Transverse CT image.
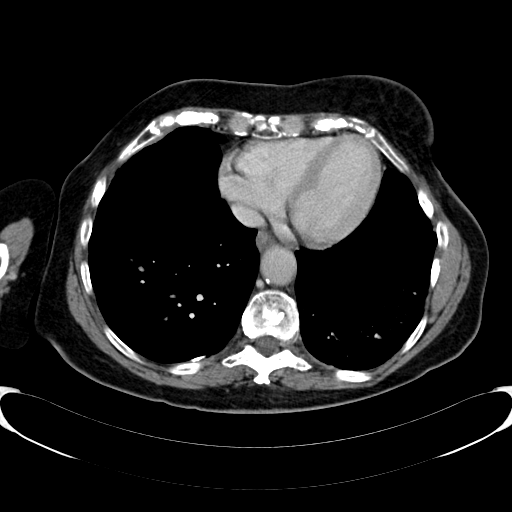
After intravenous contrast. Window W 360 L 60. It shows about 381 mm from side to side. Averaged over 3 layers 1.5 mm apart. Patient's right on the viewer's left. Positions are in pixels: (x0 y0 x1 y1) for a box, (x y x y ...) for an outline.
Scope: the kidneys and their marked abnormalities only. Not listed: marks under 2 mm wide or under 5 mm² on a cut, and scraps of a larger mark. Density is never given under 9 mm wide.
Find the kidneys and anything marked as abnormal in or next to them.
This slice is roughly 3 cm above the level of the kidneys and shows no kidney.